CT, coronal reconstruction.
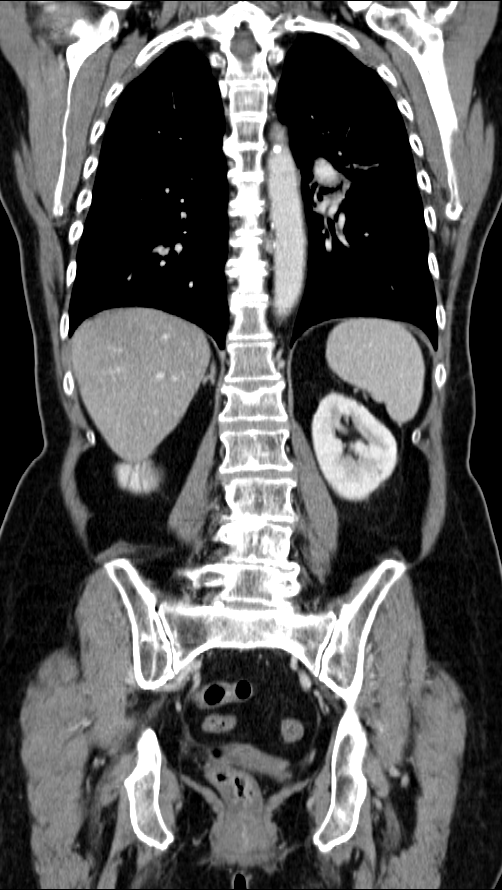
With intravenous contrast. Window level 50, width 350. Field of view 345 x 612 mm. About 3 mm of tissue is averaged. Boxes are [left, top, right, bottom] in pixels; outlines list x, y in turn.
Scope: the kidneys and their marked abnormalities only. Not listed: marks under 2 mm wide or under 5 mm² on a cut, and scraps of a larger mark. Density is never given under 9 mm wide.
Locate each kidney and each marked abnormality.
The right kidney is not seen on this cut. Left kidney tissue: outline [331, 393, 344, 395, 354, 400, 359, 406, 363, 405, 383, 425, 390, 430, 396, 441, 397, 461, 394, 469, 387, 479, 368, 497, 364, 499, 350, 499, 341, 496, 325, 480, 316, 460, 312, 438, 312, 421, 319, 404].
Left renal abnormality, at [356, 400, 362, 407]; under 5 mm on this cut.